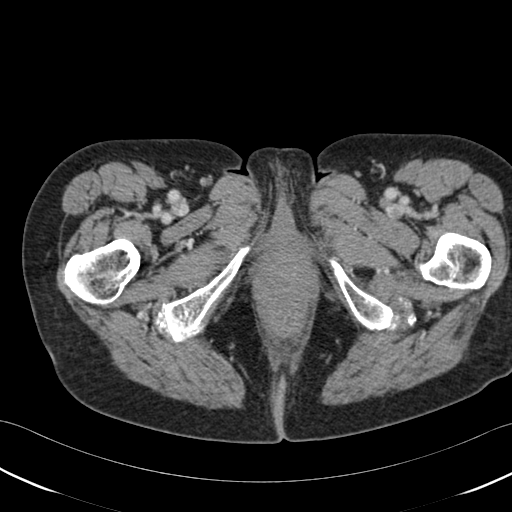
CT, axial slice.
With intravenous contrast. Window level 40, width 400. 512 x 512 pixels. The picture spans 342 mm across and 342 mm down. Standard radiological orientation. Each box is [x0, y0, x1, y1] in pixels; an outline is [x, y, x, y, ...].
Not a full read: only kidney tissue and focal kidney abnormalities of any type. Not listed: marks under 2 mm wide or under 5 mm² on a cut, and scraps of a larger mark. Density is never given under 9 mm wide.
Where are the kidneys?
This slice is roughly 18 cm below the level of the kidneys and shows no kidney.
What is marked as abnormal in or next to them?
None.